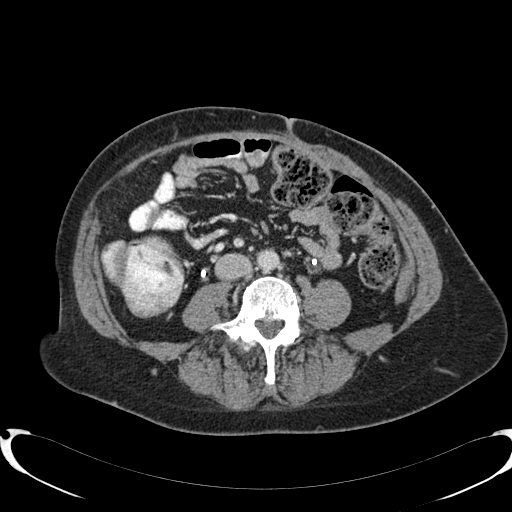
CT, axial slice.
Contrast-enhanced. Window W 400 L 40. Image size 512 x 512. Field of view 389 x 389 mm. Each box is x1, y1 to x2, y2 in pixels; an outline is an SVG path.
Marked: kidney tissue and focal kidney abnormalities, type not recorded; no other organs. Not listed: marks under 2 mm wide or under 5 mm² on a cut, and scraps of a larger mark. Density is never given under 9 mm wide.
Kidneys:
The slice lies below the level of the kidneys, by less than 3 cm; no kidney tissue is cut.